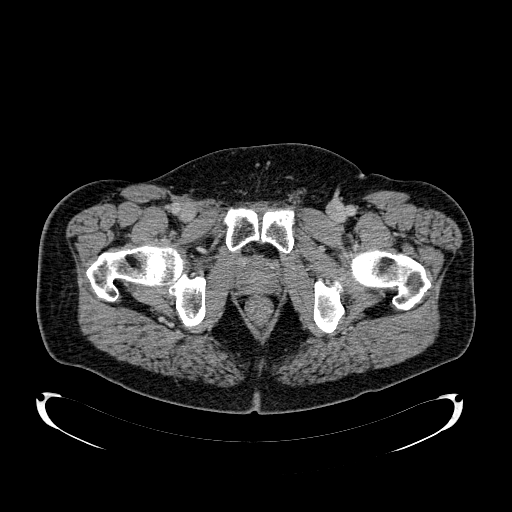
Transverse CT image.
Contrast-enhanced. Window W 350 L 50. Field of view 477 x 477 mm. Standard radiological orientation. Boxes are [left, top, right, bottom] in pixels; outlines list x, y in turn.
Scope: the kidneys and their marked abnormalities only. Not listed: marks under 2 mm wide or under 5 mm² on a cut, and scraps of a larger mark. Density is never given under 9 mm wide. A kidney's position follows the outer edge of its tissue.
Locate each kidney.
The slice lies below the level of the kidneys, by about 22 cm; no kidney tissue is cut.
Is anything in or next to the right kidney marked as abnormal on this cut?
No.
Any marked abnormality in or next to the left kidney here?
No.